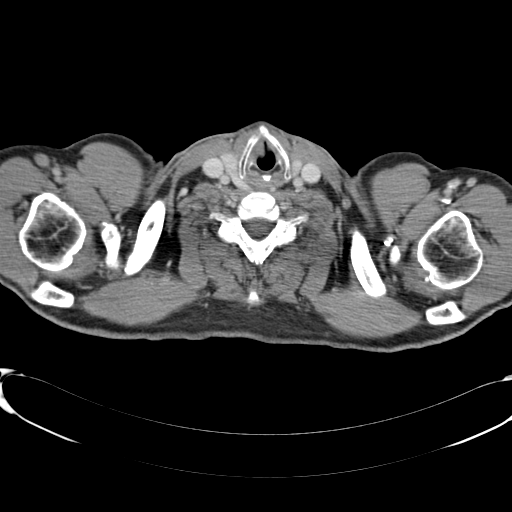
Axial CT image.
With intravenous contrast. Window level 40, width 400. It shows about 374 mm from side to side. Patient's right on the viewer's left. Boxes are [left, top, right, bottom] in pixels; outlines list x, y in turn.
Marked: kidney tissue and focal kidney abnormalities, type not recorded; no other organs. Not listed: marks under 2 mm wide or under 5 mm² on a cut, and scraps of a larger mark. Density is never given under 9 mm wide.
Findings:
The slice lies above the level of the kidneys, by about 28 cm; no kidney tissue is cut.